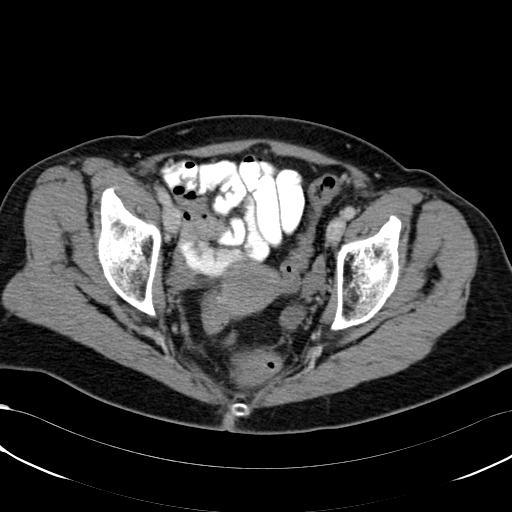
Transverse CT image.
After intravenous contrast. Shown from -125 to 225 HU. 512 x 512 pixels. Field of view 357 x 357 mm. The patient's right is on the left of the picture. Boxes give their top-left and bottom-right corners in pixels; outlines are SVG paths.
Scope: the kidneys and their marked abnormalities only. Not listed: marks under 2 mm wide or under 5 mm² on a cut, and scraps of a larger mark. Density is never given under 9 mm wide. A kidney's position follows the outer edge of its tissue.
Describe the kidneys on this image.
The slice lies below the level of the kidneys, by roughly 11 cm; no kidney tissue is cut.